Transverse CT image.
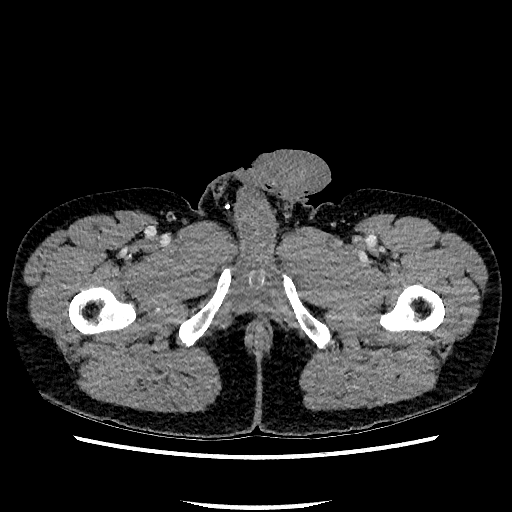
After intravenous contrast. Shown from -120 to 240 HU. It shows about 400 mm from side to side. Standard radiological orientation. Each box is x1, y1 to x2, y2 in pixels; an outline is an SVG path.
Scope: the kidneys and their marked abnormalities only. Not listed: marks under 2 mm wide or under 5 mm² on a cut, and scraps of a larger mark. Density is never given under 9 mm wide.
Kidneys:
The slice lies below the level of the kidneys, by roughly 26 cm; no kidney tissue is cut.